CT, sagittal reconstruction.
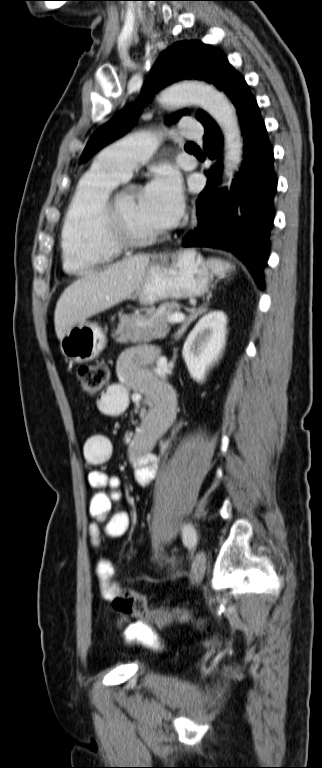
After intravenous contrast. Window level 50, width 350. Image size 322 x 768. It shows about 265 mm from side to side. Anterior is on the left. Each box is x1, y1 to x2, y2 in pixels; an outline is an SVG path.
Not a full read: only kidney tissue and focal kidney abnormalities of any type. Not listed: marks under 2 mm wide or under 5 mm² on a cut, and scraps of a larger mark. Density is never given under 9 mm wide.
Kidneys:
The left renal parenchyma is at x1=180 y1=308 x2=229 y2=384.
No focal lesion is recorded in the left kidney on this cut.